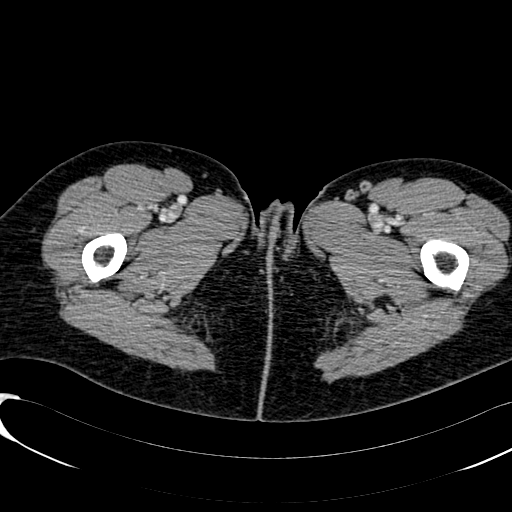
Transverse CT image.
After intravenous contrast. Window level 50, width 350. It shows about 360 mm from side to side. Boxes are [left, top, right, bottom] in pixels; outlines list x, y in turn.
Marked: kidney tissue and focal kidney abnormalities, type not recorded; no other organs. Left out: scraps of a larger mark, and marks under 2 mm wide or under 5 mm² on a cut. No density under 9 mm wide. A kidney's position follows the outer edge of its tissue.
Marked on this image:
This slice is roughly 24 cm below the level of the kidneys and shows no kidney.